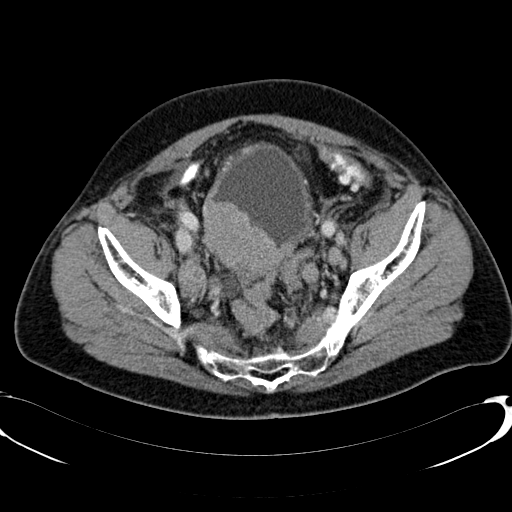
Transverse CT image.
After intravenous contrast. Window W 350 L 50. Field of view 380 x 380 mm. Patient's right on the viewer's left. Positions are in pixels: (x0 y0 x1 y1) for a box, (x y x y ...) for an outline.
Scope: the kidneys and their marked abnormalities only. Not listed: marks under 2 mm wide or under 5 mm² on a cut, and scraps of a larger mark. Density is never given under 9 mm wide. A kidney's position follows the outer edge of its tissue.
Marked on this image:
No kidney is on this slice, which lies about 12 cm below the level of the kidneys.